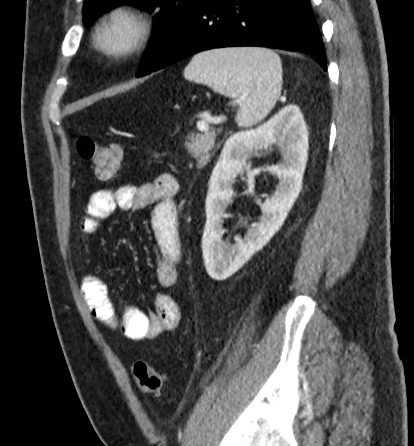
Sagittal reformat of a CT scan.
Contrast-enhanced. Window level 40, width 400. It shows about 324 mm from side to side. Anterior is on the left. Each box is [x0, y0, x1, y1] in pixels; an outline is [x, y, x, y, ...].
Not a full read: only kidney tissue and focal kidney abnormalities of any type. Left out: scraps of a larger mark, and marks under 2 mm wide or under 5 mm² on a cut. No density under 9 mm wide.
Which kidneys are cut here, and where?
Left kidney tissue: [200, 103, 310, 282].
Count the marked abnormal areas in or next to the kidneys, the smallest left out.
None.
The left kidney shows no marked focal abnormality here.